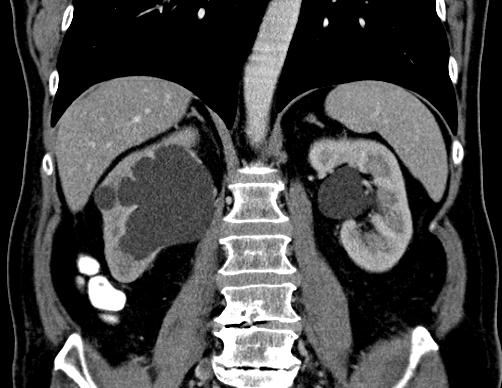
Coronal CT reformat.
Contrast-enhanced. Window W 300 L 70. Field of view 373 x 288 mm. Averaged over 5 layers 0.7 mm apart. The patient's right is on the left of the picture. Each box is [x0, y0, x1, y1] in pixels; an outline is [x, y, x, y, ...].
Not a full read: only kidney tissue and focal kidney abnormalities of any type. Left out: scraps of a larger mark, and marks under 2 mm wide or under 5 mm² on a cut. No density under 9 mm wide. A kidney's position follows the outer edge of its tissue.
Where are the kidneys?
Right kidney tissue: in two parts, outline [145, 148, 155, 149, 152, 154, 145, 156, 140, 161, 131, 174, 122, 183, 119, 191, 119, 195, 122, 202, 132, 211, 127, 222, 127, 227, 124, 235, 118, 242, 118, 243, 124, 252, 130, 253, 138, 257, 144, 257, 153, 251, 158, 252, 148, 268, 136, 280, 129, 283, 121, 283, 115, 279, 107, 264, 105, 254, 103, 215, 101, 212, 102, 209, 109, 210, 114, 206, 116, 202, 115, 194, 117, 192, 112, 187, 100, 186, 105, 181, 117, 164, 126, 156, 136, 150] and outline [184, 130, 191, 130, 193, 132, 196, 140, 196, 144, 194, 147, 180, 145, 175, 143, 172, 140, 168, 143, 165, 142, 168, 137, 170, 137, 176, 133]. Left kidney [307, 137, 415, 275].
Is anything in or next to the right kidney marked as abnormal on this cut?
Yes. Lesion of the right kidney, 19 by 18 mm, outline [102, 186, 113, 187, 117, 192, 115, 195, 116, 196, 115, 206, 110, 210, 99, 209, 95, 201, 95, 190, 98, 187]; attenuation near 0 HU, near water density.
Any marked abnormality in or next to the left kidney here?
No. No lesion is recorded in the left kidney on this cut.